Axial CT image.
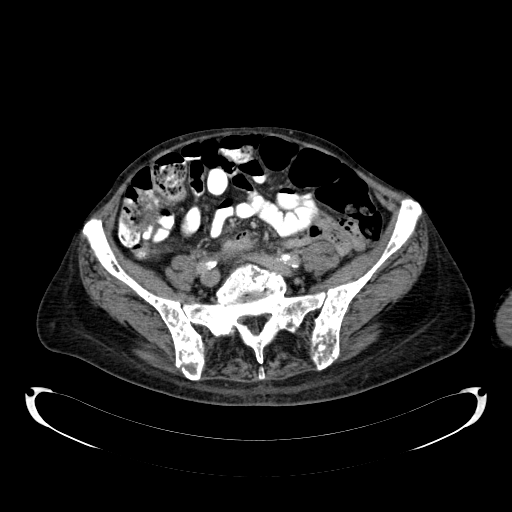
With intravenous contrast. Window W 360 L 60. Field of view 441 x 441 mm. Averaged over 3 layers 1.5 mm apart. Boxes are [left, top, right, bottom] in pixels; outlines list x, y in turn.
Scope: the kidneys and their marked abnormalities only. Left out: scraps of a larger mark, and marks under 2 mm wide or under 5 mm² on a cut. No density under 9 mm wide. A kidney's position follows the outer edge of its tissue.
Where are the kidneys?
This slice is less than 3 cm below the level of the kidneys and shows no kidney.
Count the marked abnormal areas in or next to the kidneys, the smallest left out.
None.